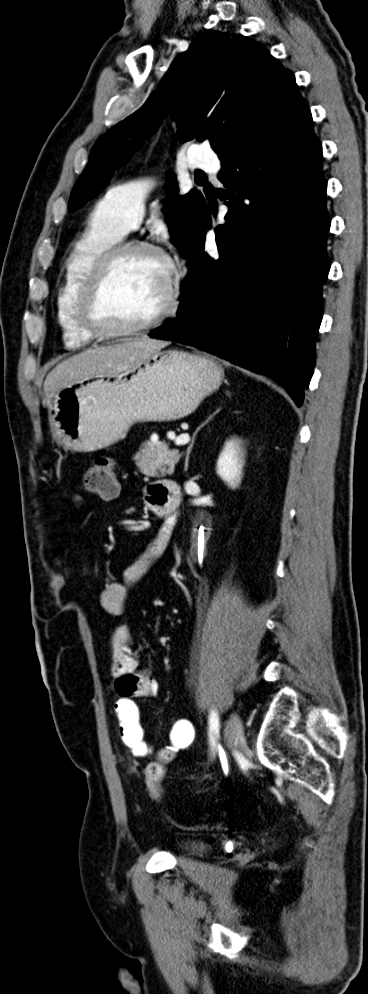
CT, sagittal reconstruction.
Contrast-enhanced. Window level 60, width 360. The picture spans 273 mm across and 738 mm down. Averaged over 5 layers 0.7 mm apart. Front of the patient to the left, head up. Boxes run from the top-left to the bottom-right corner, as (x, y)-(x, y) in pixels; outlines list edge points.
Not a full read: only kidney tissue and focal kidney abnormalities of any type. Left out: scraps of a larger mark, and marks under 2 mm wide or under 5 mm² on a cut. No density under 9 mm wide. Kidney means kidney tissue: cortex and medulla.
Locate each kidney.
Left kidney tissue: outline (231, 439) (235, 439) (238, 442) (243, 453) (242, 475) (240, 478) (239, 485) (235, 488) (228, 485) (218, 476) (216, 472) (217, 460) (224, 445) (228, 440).
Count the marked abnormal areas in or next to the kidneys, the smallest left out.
None.
No focal abnormality is marked in the left kidney on this image.